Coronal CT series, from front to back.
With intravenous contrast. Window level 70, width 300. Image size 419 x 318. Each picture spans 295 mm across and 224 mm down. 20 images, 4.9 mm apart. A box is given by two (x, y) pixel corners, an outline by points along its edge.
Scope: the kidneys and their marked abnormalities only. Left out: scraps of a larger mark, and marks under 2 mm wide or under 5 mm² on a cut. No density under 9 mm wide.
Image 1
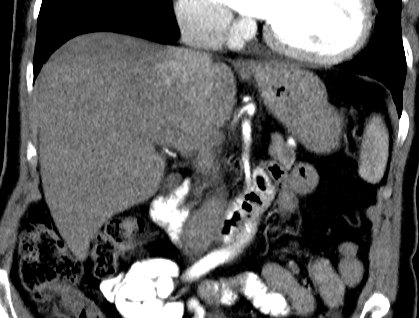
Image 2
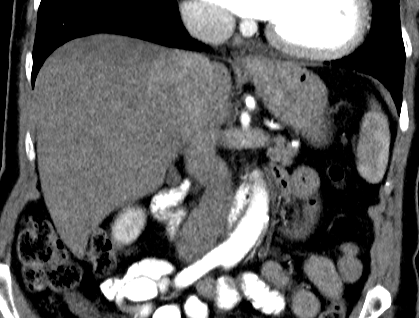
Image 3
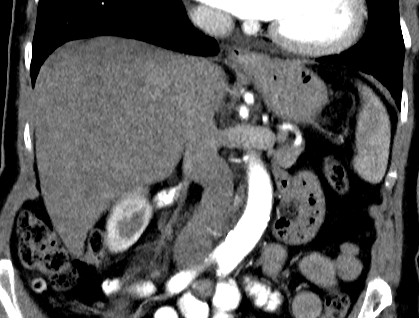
The right kidney comes into view on image 2. On image 2, right kidney (112, 205)-(148, 245). No lesion is marked on images 1 to 3.
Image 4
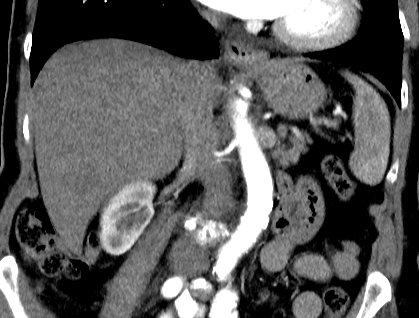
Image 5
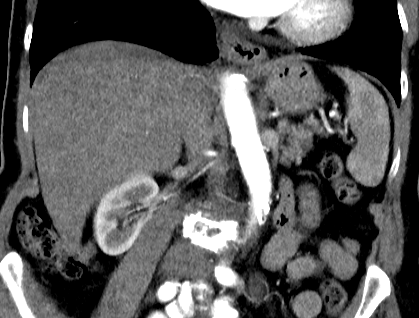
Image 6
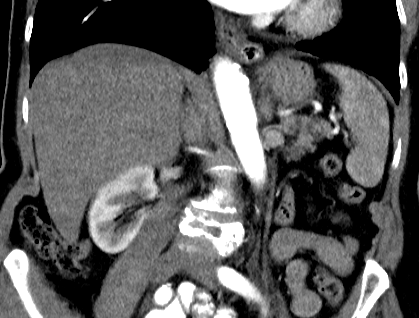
Image 6: right kidney (86, 166)-(160, 255). Images 4 to 6: no lesion recorded.
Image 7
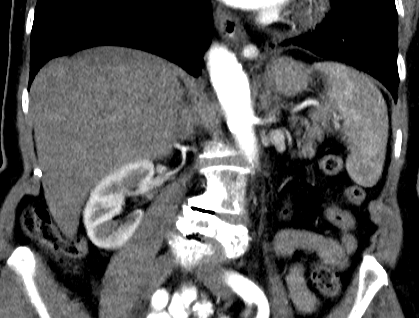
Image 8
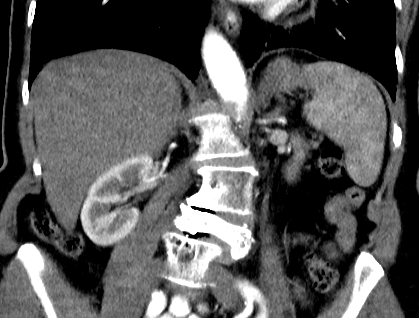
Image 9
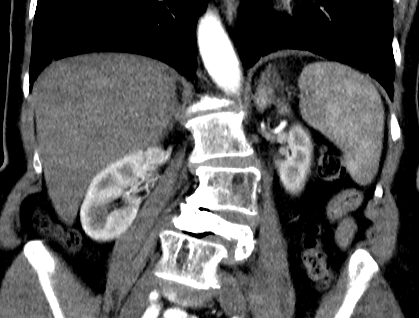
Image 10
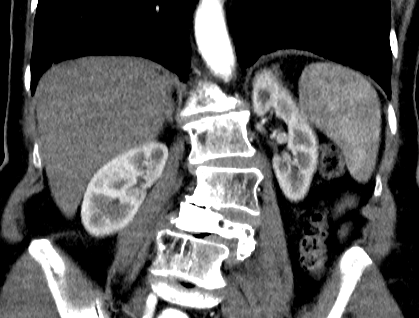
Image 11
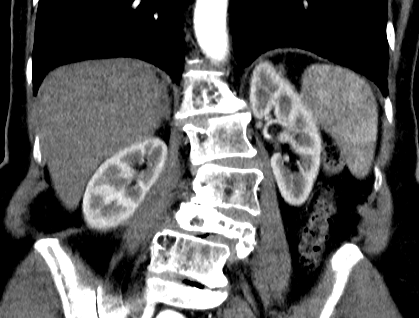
Left kidney: first seen on image 8. On image 9, right kidney (79, 146)-(168, 242). Images 7 to 11: no lesion recorded.
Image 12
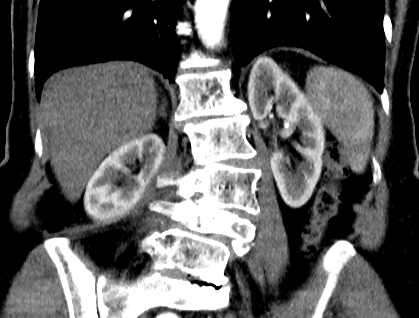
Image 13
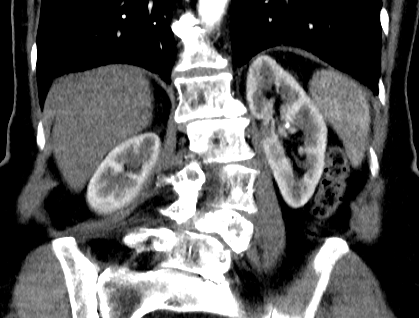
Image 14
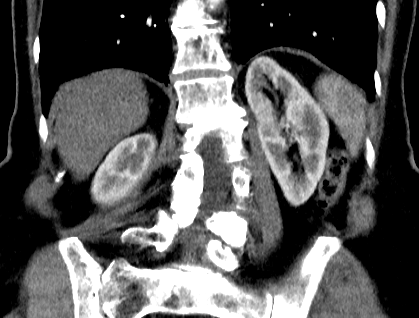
On image 12, right kidney (82, 132)-(166, 224) and left kidney (246, 55)-(326, 210). No lesion is marked on images 12 to 14.
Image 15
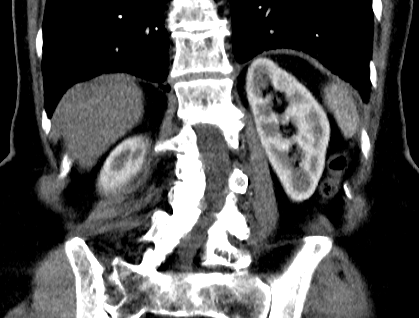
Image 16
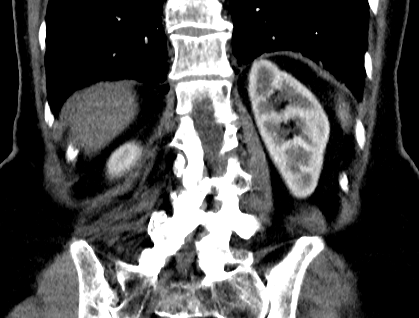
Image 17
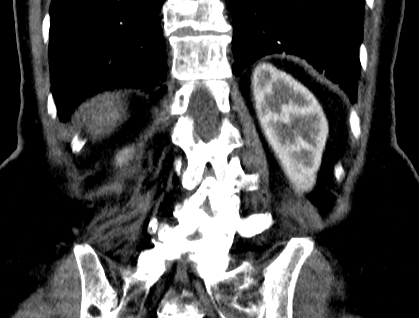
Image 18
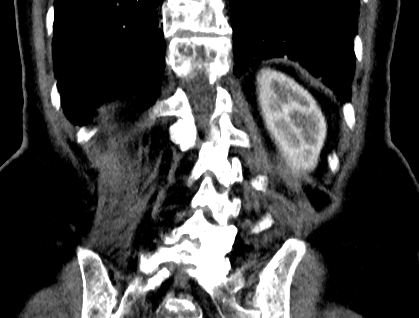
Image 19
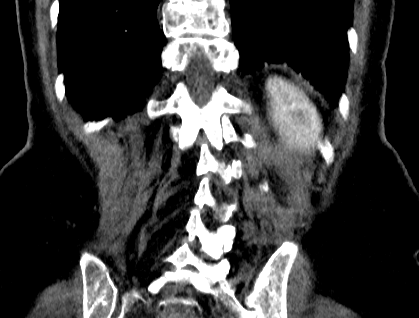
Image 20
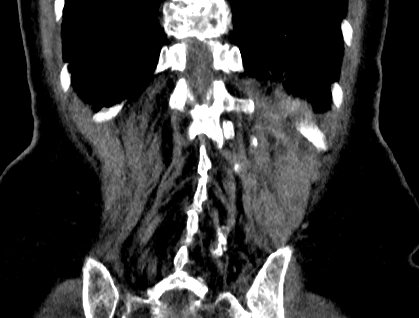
Image 19: left kidney (265, 76)-(324, 155). Images 15 to 20: no lesion recorded. The right kidney ends on image 16. Left kidney: last seen on image 19.
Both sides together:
Right kidney: about 10 cm long, about 110 mL of kidney tissue, no marked lesions.
The left kidney measures about 11 cm from pole to pole (tissue volume about 130 mL), with no marked lesions.